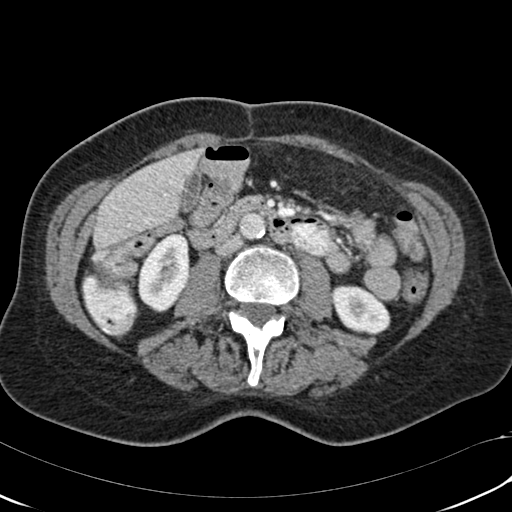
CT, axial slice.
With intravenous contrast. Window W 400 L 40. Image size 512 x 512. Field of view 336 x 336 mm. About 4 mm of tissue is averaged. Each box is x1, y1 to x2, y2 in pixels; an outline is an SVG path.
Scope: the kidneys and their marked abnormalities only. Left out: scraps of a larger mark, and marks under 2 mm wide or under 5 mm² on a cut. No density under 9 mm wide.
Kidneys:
Right kidney tissue: x1=136 y1=232 x2=191 y2=314, cut through its lower pole. The left renal parenchyma is at x1=331 y1=284 x2=391 y2=335, cut through its lower pole.
No lesion is recorded in either kidney on this cut.